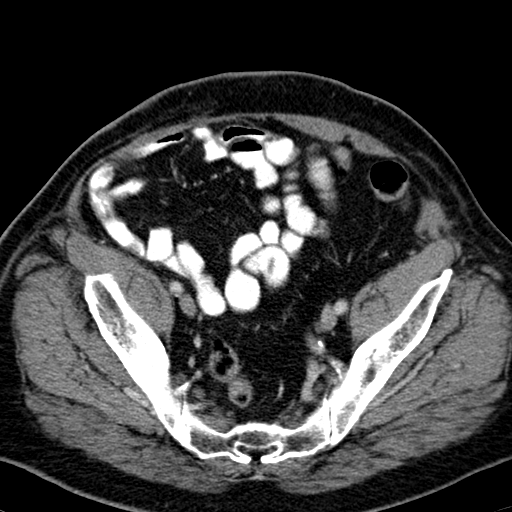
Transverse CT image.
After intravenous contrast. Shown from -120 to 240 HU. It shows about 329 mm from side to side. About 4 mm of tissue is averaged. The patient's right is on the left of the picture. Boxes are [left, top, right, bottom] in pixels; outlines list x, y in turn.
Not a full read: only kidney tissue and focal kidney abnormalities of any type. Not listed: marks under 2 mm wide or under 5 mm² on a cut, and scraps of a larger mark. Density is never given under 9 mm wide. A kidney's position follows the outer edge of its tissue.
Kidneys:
The slice lies below the level of the kidneys, by about 10 cm; no kidney tissue is cut.